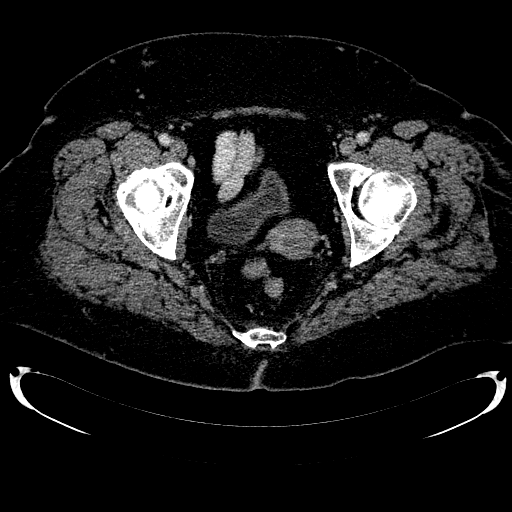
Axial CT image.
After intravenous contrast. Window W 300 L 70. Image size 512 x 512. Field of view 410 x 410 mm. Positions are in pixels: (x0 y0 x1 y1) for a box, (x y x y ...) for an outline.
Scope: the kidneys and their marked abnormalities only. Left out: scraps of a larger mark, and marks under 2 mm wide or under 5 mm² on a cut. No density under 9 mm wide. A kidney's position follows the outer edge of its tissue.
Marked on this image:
No kidney is on this slice, which lies about 14 cm below the level of the kidney.